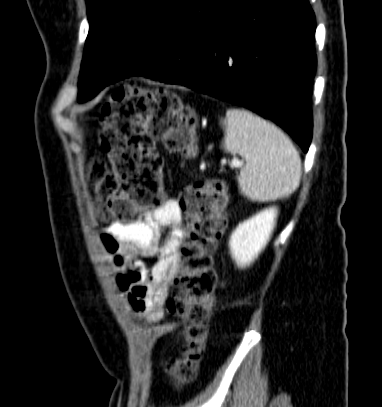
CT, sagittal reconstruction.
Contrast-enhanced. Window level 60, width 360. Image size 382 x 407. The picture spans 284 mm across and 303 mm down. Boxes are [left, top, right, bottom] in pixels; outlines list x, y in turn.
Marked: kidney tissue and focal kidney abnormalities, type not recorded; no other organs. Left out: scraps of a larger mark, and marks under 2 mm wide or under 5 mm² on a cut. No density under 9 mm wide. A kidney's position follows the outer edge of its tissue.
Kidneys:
The left renal parenchyma is at [228, 207, 279, 267].
No focal abnormality is marked in the left kidney on this image.